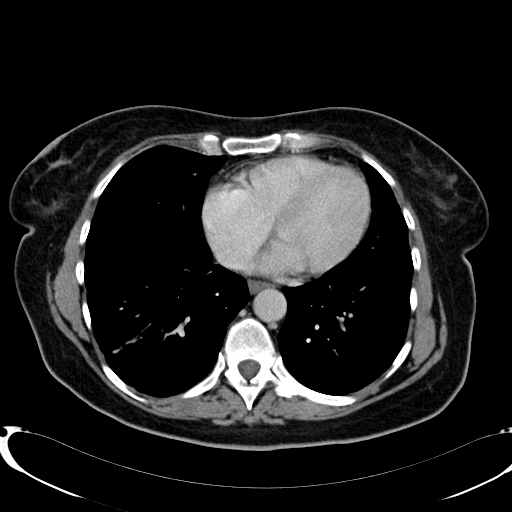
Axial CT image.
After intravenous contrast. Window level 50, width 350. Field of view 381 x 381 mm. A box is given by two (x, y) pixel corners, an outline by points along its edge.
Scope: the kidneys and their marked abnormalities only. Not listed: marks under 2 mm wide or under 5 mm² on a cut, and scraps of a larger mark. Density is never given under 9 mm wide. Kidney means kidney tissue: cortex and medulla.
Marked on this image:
This slice is roughly 8 cm above the level of the kidneys and shows no kidney.